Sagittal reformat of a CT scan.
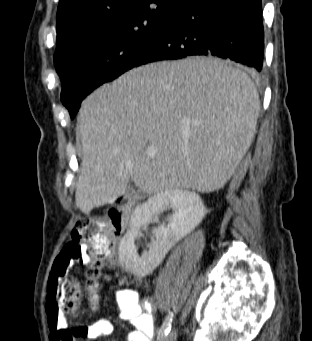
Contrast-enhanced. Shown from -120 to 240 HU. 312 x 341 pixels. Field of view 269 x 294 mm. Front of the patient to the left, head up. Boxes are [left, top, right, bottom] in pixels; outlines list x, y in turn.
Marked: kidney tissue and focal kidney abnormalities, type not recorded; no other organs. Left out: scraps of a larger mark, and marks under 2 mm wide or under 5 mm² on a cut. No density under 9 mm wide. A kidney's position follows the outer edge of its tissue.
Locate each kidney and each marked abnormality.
The right renal parenchyma is at [116, 186, 211, 281].